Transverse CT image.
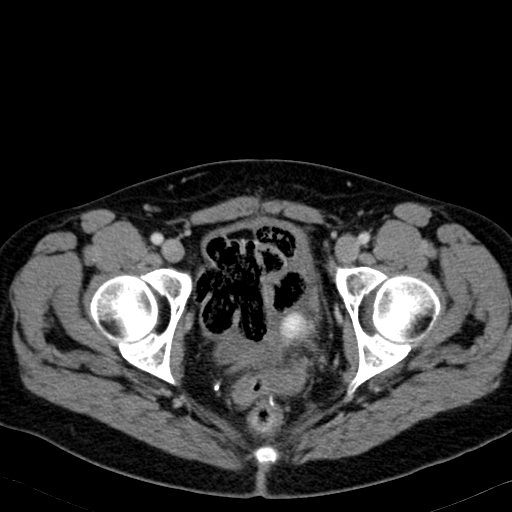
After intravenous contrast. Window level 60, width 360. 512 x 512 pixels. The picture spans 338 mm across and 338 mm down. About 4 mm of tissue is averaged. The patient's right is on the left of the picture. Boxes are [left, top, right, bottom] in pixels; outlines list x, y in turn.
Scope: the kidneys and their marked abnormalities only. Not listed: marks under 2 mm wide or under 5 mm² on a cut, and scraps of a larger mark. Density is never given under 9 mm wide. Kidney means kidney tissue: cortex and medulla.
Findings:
No kidney is on this slice, which lies about 15 cm below the level of the kidneys.